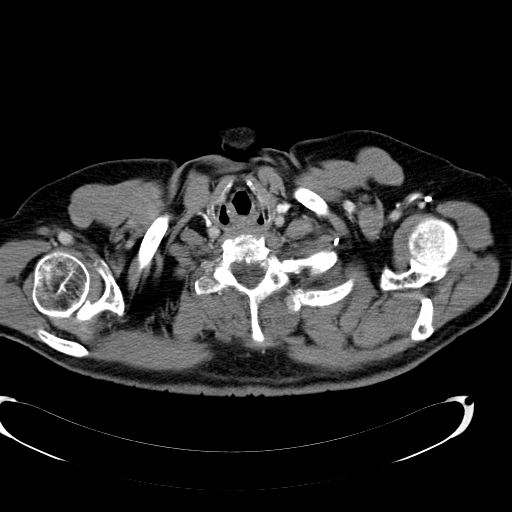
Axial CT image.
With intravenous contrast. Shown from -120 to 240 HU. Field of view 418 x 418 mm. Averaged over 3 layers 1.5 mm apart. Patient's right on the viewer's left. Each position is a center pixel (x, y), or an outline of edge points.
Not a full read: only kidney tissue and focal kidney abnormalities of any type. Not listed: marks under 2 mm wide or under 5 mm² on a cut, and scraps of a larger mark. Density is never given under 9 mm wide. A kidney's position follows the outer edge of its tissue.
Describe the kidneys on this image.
No kidney is on this slice, which lies roughly 27 cm above the level of the kidneys.